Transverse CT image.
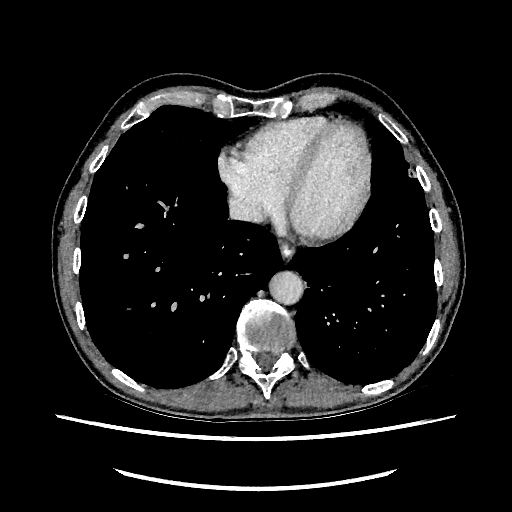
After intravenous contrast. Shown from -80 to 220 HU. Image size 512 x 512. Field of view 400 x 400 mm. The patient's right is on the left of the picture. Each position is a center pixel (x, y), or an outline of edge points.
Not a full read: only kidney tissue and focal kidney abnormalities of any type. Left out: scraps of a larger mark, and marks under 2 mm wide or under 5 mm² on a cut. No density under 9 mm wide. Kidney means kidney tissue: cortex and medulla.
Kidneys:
No kidney is on this slice, which lies roughly 5 cm above the level of the kidneys.